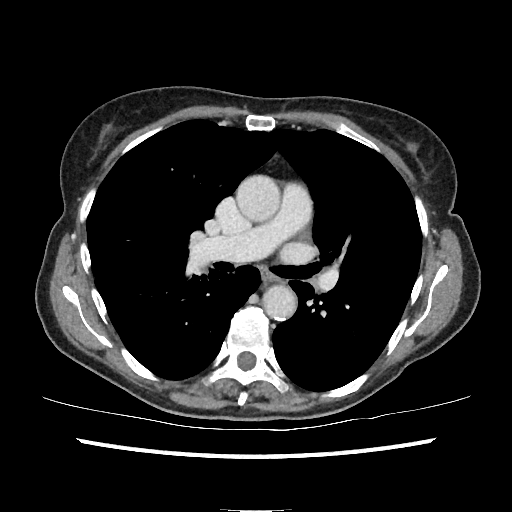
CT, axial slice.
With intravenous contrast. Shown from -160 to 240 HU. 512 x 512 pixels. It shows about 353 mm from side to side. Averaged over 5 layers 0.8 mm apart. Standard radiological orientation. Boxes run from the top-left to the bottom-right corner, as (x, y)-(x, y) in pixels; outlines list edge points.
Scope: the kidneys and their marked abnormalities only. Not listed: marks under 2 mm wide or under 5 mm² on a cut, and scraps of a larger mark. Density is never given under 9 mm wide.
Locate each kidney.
This slice is about 14 cm above the level of the kidneys and shows no kidney.
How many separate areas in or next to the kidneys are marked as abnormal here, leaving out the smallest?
None.